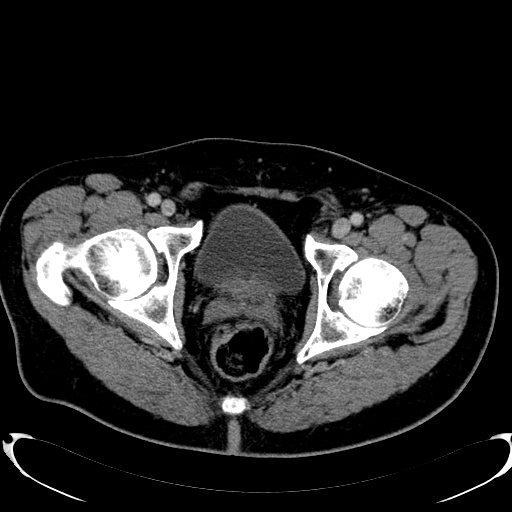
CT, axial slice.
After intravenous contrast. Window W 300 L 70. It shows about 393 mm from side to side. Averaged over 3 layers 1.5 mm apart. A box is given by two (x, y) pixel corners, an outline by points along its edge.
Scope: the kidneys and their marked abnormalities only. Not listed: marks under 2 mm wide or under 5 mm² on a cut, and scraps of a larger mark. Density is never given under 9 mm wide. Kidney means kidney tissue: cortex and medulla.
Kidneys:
The slice lies below the level of the kidneys, by roughly 17 cm; no kidney tissue is cut.